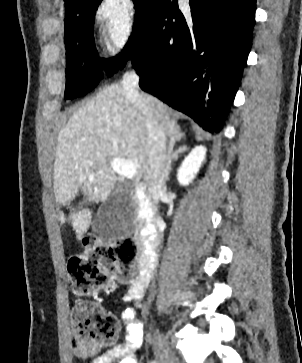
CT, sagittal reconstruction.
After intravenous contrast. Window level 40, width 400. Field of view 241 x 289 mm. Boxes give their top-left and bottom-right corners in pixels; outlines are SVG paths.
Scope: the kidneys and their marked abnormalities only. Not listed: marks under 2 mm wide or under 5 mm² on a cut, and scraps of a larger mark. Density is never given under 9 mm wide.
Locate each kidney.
Right kidney tissue: x1=175 y1=143 x2=208 y2=190.
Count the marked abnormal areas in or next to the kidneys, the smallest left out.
None.
The right kidney shows no marked lesion here.